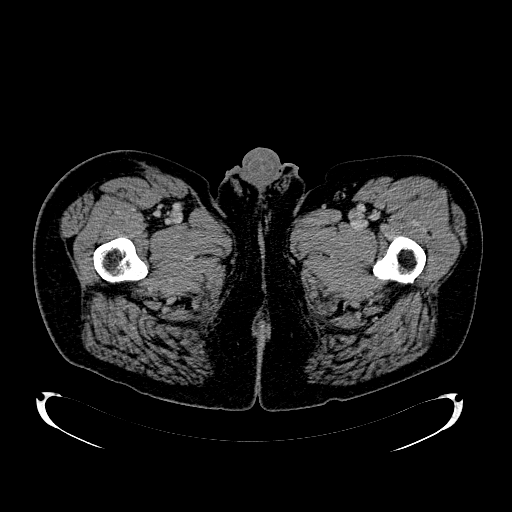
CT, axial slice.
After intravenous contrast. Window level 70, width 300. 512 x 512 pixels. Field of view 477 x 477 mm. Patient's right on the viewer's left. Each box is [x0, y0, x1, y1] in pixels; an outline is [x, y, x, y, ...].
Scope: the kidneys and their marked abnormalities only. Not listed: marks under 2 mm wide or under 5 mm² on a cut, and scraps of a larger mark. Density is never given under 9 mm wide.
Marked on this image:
No kidney is on this slice, which lies roughly 28 cm below the level of the kidneys.